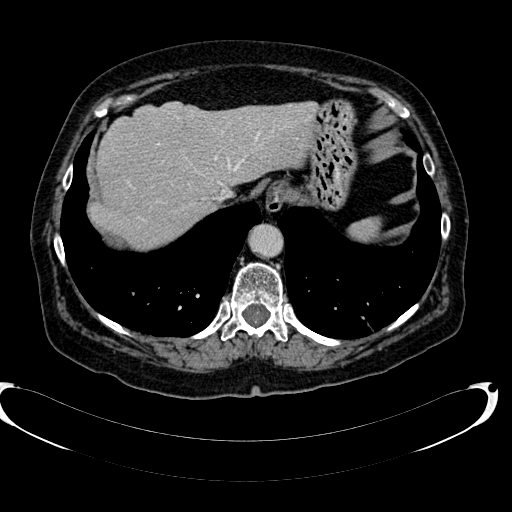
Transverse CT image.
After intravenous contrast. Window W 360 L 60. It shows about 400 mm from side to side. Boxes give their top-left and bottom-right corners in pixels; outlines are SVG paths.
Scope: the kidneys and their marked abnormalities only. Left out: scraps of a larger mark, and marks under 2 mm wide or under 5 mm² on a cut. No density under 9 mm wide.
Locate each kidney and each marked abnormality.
No kidney is on this slice, which lies about 4 cm above the level of the kidneys.